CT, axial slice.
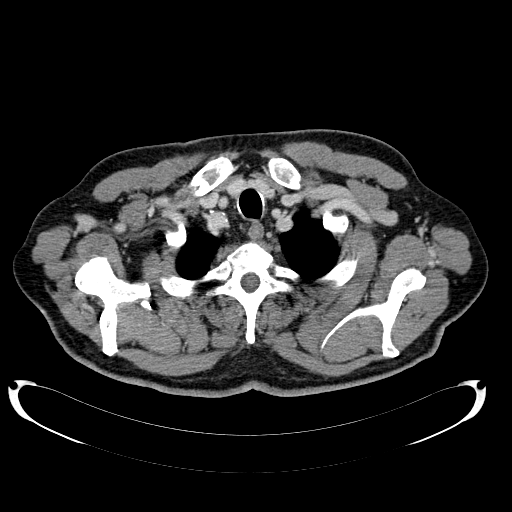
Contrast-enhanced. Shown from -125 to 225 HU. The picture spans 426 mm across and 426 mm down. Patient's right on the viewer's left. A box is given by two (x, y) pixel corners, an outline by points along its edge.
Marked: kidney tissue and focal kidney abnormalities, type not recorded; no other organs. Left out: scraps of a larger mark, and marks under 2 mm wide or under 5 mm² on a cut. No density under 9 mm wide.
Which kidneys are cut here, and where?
This slice is roughly 26 cm above the level of the kidneys and shows no kidney.
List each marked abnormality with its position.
None.